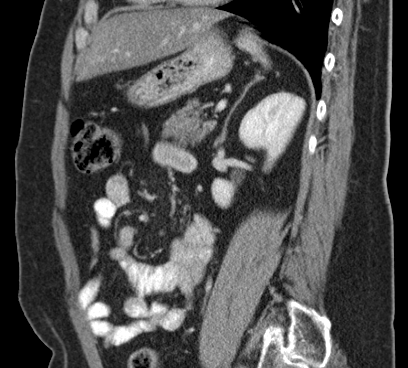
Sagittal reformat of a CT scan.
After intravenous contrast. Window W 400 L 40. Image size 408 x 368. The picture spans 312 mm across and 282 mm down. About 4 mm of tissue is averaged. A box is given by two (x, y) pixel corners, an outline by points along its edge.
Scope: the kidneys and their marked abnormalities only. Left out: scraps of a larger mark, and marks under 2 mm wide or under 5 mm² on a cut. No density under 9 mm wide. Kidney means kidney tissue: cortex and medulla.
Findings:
Left kidney tissue: in two parts, outline (217, 179) (231, 183) (232, 197) (226, 206) (221, 206) (216, 203) (212, 192) (212, 184) and outline (283, 92) (302, 99) (304, 101) (305, 107) (289, 140) (284, 146) (281, 153) (274, 161) (272, 166) (267, 168) (265, 166) (268, 157) (267, 155) (260, 147) (257, 149) (246, 146) (246, 144) (241, 139) (240, 127) (247, 113) (253, 108) (268, 96).
The left kidney shows no marked lesion here.